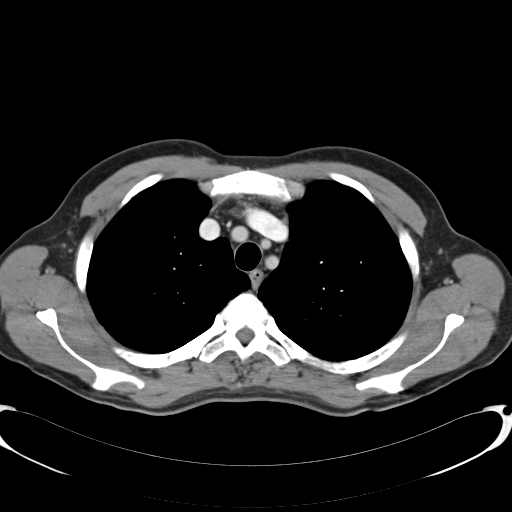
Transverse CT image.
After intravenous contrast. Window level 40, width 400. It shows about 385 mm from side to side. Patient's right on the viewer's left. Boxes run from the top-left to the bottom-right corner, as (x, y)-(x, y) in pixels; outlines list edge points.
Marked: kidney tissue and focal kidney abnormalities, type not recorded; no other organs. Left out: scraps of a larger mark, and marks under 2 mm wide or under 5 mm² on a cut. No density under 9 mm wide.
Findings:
This slice is roughly 26 cm above the level of the kidneys and shows no kidney.